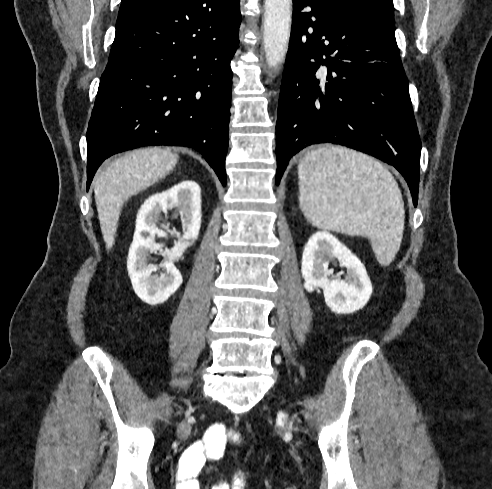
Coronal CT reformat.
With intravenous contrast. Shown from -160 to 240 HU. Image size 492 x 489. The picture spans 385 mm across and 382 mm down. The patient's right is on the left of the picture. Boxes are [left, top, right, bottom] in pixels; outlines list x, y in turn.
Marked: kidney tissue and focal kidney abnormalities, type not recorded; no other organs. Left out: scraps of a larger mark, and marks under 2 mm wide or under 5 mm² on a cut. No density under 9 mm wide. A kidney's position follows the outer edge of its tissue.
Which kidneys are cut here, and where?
Right kidney [125, 178, 204, 307]. The left renal parenchyma is at [299, 228, 375, 316].
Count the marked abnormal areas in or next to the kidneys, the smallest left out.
One.
6 x 5 mm abnormality of the right kidney, lateral mid portion, at [140, 230, 150, 238].
The left kidney shows no marked abnormality here.